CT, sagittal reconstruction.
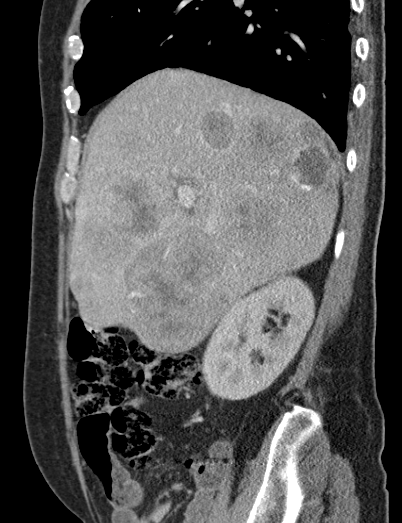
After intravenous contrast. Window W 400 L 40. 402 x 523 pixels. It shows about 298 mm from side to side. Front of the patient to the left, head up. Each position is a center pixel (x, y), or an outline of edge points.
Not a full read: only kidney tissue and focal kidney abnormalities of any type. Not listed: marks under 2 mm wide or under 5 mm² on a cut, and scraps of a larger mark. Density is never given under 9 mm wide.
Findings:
Right kidney tissue: outline (286, 278) (298, 279) (311, 293) (315, 302) (315, 316) (313, 319) (313, 323) (301, 346) (280, 375) (268, 387) (258, 393) (245, 399) (232, 399) (216, 394) (210, 388) (205, 376) (204, 362) (206, 359) (205, 353) (213, 338) (218, 324) (229, 309) (238, 301) (275, 281).
No abnormality is recorded in the right kidney on this cut.